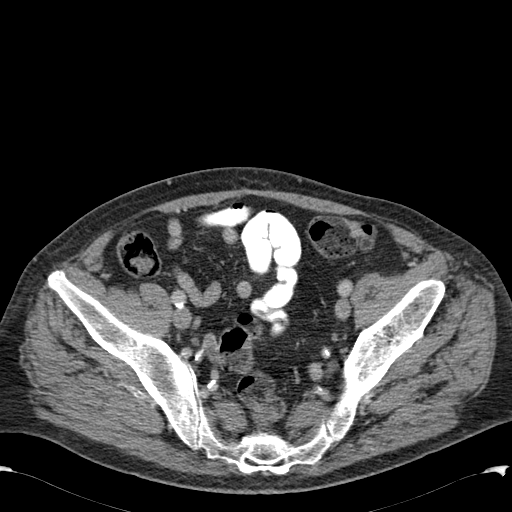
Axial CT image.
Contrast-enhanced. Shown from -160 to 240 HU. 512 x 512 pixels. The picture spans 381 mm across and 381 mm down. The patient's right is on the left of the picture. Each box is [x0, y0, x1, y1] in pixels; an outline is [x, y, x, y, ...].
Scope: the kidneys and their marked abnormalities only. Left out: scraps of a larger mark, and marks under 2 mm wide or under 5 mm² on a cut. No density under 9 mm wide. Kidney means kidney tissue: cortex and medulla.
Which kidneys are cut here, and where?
No kidney is on this slice, which lies roughly 12 cm below the level of the kidneys.
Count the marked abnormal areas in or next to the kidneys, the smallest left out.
None.